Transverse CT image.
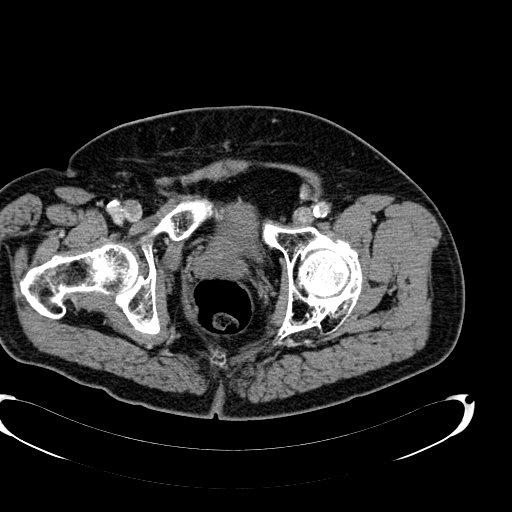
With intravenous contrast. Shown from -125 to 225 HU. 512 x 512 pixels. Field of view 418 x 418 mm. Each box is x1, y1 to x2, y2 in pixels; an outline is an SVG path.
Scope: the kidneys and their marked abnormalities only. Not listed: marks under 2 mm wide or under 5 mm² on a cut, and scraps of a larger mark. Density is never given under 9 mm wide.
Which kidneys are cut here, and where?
No kidney is on this slice, which lies about 15 cm below the level of the kidneys.
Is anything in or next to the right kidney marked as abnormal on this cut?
No.
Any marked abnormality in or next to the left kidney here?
No.